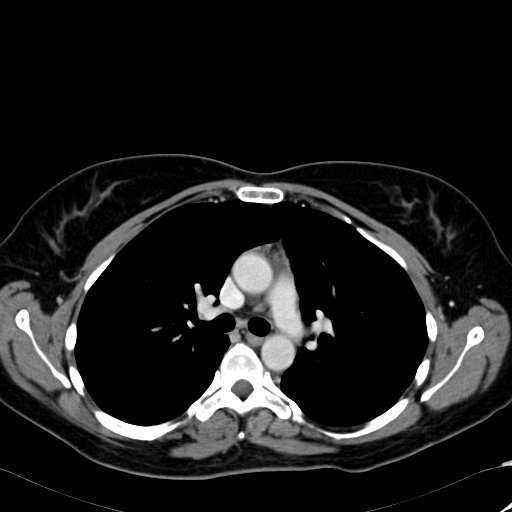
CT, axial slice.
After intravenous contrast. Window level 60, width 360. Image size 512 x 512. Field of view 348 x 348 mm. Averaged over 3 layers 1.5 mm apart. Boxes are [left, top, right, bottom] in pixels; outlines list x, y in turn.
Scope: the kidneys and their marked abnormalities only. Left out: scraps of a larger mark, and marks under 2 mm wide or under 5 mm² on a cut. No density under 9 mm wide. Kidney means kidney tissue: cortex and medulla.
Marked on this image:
No kidney is on this slice, which lies about 16 cm above the level of the kidneys.